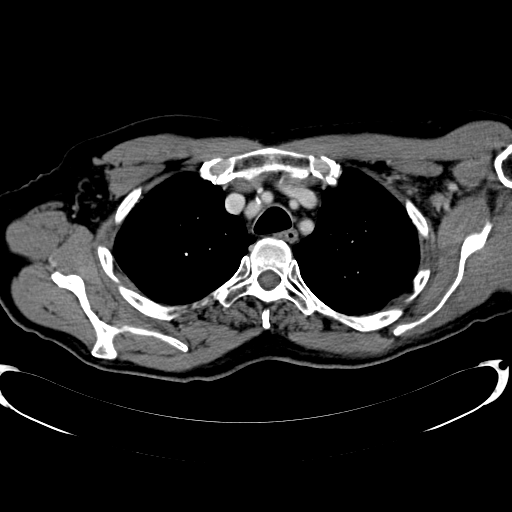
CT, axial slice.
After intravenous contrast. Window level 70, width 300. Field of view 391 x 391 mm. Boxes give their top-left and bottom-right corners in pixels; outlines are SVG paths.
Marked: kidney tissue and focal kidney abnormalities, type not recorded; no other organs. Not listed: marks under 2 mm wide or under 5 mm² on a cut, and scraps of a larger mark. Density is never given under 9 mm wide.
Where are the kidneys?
No kidney is on this slice, which lies roughly 24 cm above the level of the kidneys.
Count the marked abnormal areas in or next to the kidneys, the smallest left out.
None.